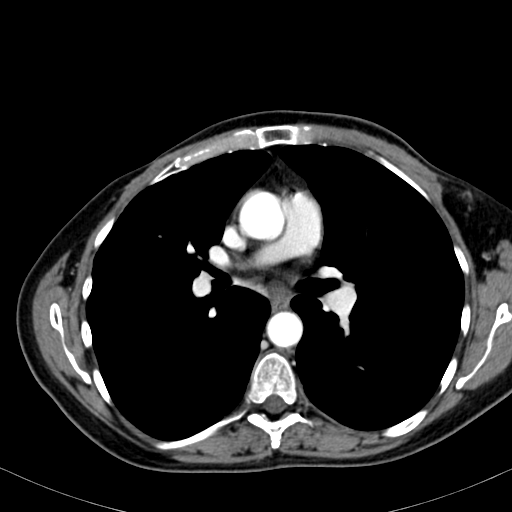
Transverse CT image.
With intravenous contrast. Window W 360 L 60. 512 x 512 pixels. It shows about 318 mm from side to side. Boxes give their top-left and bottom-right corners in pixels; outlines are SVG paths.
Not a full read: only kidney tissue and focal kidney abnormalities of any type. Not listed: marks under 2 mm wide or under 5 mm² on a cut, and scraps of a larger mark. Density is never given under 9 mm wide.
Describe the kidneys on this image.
The slice lies above the level of the kidneys, by roughly 14 cm; no kidney tissue is cut.